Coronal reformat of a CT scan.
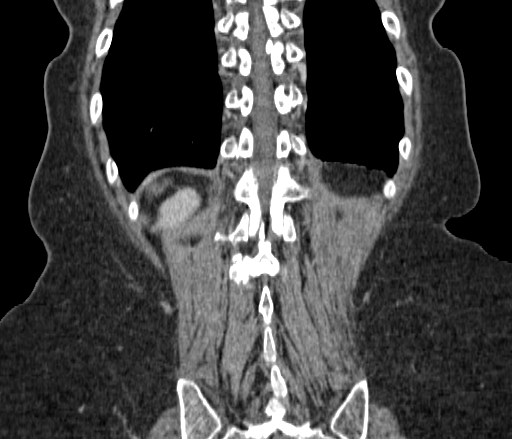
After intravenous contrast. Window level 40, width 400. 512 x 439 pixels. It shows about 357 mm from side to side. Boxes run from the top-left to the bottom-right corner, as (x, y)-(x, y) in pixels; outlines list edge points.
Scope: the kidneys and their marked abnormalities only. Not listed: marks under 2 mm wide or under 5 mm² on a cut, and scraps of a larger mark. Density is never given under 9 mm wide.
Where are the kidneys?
Right kidney tissue: outline (191, 187) (198, 194) (198, 204) (189, 215) (177, 224) (160, 224) (159, 207) (161, 204) (167, 198) (172, 196) (180, 189) (188, 189). No left kidney on this image.
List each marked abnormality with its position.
No focal abnormality is marked in the right kidney on this image.